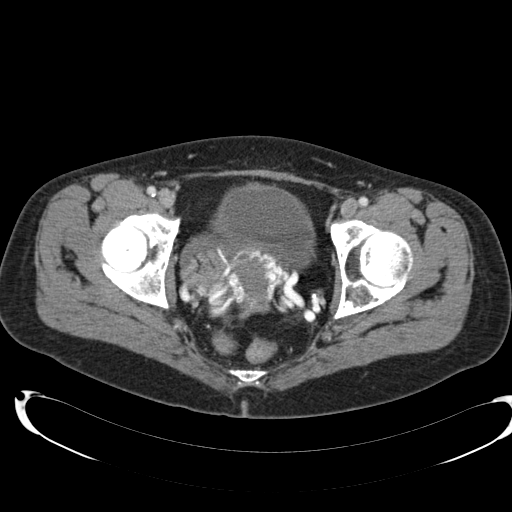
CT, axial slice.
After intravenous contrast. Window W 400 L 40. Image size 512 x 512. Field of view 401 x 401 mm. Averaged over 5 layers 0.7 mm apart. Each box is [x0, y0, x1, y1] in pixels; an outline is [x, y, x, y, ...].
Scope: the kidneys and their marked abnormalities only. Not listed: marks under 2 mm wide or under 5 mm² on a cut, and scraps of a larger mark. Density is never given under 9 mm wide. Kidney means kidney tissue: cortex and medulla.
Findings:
No kidney is on this slice, which lies roughly 12 cm below the level of the kidneys.